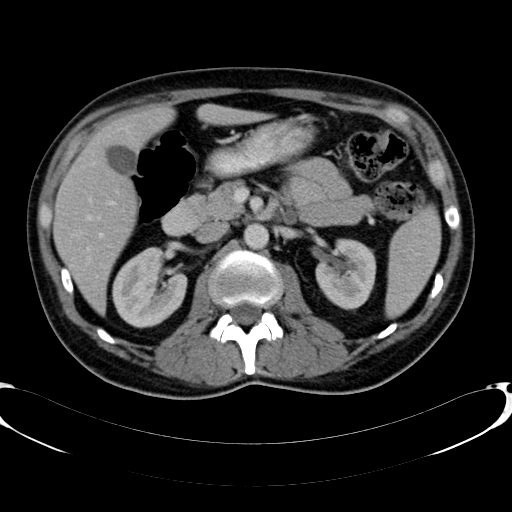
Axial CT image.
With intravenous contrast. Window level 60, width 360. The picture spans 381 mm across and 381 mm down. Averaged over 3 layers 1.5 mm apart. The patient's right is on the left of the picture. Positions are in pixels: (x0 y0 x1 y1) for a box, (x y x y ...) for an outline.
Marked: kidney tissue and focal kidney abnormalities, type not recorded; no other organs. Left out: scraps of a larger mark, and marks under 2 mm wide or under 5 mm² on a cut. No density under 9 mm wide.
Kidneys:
Right kidney tissue: outline (149 247 157 247 158 249 163 251 163 255 161 256 161 258 163 259 163 266 161 267 159 274 157 275 156 293 158 294 163 292 165 282 175 274 183 274 187 278 186 293 179 308 174 310 161 323 152 325 151 327 136 327 135 325 126 323 124 319 121 317 121 315 118 313 117 307 114 304 113 297 114 282 122 267 130 259 136 257 138 254 148 249); the slice crosses its interpolar region. Left kidney tissue: outline (340 239 349 239 350 241 363 243 372 251 376 261 374 288 372 289 372 292 368 297 367 301 356 309 344 309 338 305 333 304 321 292 316 280 316 269 318 263 320 262 327 263 334 270 341 274 346 273 349 267 351 266 351 263 343 255 340 254 341 252 336 246 336 242); the slice crosses its interpolar region.
No focal abnormality is marked in either kidney on this image.